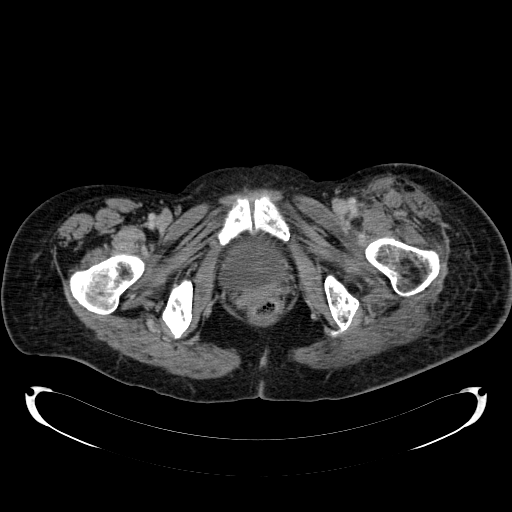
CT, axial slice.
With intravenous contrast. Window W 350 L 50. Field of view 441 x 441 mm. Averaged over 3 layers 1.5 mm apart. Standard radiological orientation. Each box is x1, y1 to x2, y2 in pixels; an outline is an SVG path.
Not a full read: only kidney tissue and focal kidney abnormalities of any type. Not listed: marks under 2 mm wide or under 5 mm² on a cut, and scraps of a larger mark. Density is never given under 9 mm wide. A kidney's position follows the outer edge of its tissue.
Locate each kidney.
The slice lies below the level of the kidneys, by roughly 14 cm; no kidney tissue is cut.
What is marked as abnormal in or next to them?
None.